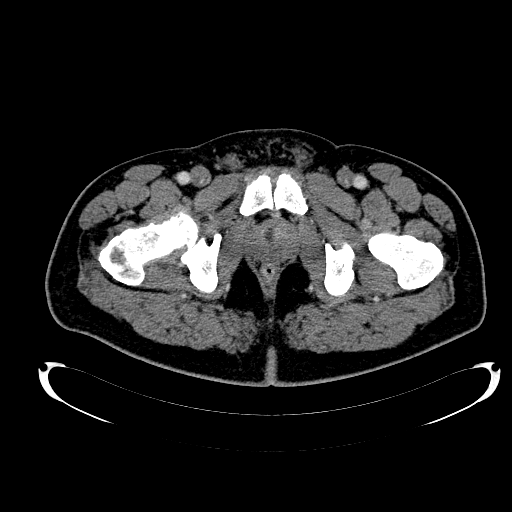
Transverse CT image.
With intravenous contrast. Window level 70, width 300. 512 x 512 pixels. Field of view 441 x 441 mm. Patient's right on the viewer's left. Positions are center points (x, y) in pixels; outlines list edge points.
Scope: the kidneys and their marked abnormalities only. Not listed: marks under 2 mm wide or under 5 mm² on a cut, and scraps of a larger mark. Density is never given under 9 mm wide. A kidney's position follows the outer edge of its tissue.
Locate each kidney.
This slice is roughly 19 cm below the level of the kidneys and shows no kidney.
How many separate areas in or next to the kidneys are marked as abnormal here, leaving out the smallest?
None.